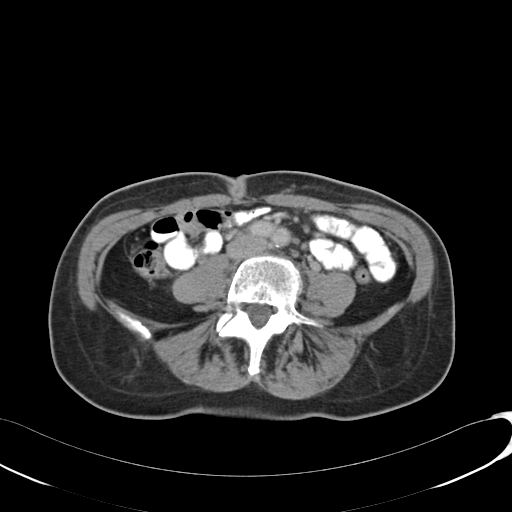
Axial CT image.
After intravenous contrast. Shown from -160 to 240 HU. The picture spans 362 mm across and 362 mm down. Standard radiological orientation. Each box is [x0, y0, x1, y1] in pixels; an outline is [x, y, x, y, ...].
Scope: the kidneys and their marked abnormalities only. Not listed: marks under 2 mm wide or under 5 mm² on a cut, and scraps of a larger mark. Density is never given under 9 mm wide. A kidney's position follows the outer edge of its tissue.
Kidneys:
The slice lies below the level of the kidneys, by about 3 cm; no kidney tissue is cut.